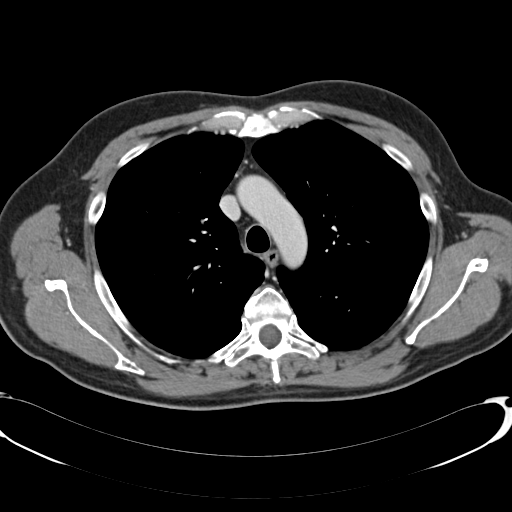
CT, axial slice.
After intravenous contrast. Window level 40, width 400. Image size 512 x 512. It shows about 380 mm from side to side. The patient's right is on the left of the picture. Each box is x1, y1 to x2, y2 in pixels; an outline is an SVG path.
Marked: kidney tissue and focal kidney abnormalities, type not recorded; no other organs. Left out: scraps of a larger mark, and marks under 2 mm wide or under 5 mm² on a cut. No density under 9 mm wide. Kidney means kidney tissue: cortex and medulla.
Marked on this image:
This slice is roughly 17 cm above the level of the kidneys and shows no kidney.